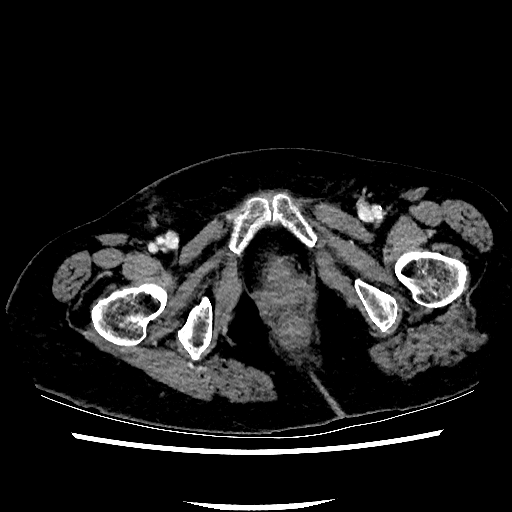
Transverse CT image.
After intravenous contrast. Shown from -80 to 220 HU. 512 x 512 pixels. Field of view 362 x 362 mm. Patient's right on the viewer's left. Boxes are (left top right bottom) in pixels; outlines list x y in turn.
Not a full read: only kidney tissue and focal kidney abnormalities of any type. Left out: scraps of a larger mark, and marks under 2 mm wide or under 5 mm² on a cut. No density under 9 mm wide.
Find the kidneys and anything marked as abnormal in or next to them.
The slice lies below the level of the kidneys, by roughly 18 cm; no kidney tissue is cut.